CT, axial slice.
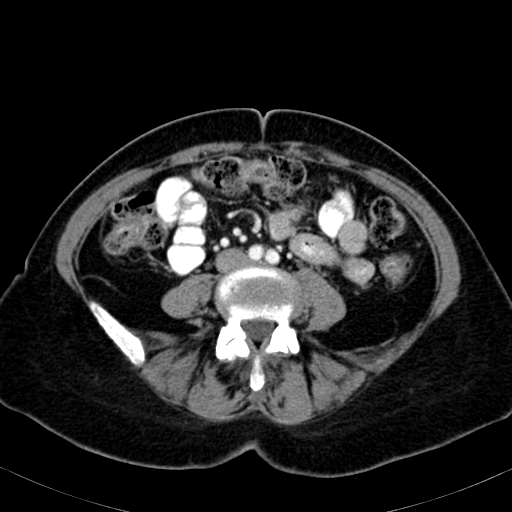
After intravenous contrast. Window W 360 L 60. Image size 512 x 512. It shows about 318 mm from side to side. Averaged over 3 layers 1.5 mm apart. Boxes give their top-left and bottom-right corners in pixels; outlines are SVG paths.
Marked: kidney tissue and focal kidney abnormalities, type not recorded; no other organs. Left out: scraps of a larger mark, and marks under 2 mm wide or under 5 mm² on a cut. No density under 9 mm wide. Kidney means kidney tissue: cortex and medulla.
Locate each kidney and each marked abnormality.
No kidney is on this slice, which lies roughly 4 cm below the level of the kidneys.